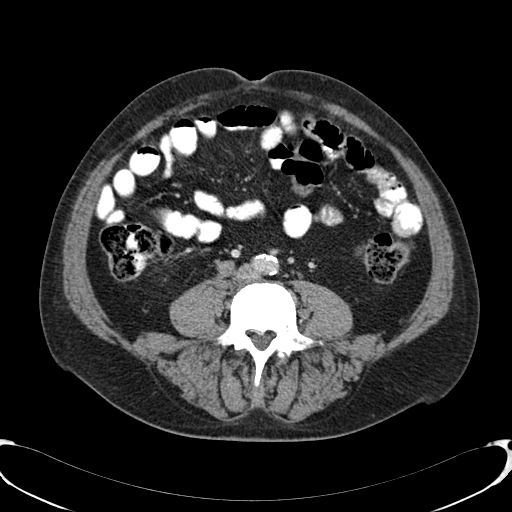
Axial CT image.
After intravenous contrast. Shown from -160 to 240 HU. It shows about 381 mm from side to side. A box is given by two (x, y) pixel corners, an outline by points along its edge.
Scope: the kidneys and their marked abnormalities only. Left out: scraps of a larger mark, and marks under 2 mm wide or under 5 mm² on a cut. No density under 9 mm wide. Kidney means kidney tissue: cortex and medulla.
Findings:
This slice is less than 3 cm below the level of the kidneys and shows no kidney.